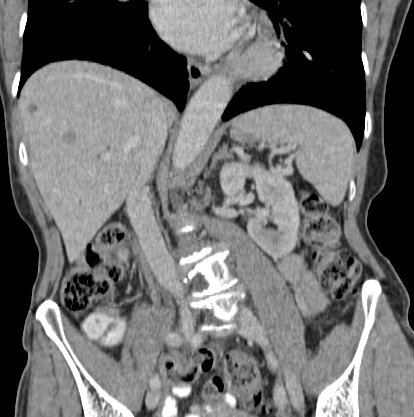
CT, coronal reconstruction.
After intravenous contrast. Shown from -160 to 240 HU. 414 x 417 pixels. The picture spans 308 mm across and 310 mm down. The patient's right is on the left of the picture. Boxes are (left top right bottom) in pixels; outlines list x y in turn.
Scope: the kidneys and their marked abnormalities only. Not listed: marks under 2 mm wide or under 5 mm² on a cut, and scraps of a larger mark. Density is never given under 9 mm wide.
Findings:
Right kidney tissue: (116 246 131 260). Left kidney tissue: (218 159 301 264).
No focal lesion is recorded in either kidney on this cut.